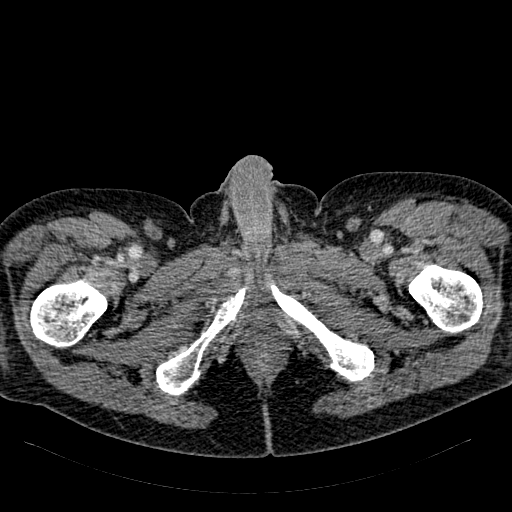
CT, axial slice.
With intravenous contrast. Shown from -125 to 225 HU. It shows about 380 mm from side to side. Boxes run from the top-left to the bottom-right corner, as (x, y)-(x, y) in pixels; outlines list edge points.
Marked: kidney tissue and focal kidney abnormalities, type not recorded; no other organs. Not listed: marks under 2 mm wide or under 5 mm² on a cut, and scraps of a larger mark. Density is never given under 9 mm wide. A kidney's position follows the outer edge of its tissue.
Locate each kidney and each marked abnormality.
No kidney is on this slice, which lies about 22 cm below the level of the kidneys.